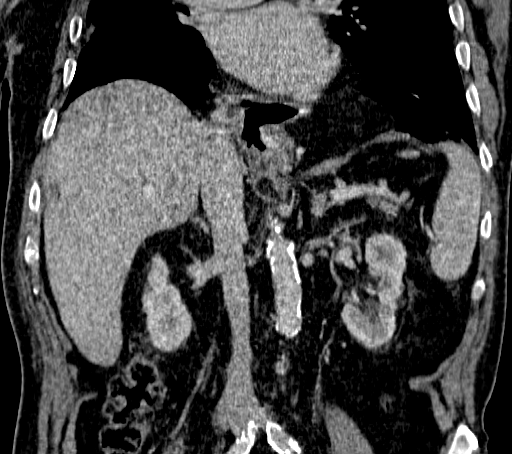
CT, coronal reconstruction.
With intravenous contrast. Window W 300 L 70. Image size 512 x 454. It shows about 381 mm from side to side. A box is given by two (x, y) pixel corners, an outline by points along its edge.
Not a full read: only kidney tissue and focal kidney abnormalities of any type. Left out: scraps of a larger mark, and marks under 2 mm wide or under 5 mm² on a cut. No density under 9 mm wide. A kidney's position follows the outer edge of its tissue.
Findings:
The right renal parenchyma is at (140, 254)-(193, 355). Left kidney tissue: outline (376, 234) (390, 234) (392, 236) (396, 236) (401, 240) (408, 256) (406, 259) (406, 266) (402, 277) (403, 293) (396, 300) (396, 326) (393, 337) (390, 341) (388, 341) (380, 347) (376, 349) (368, 349) (354, 337) (344, 325) (342, 320) (342, 310) (343, 307) (346, 304) (349, 304) (351, 306) (355, 306) (361, 309) (367, 318) (378, 317) (378, 310) (381, 303) (381, 283) (377, 278) (368, 274) (368, 265) (365, 258) (366, 240).
Focal lesion of the right kidney, at (142, 285)-(153, 293); seen only at its margin on this cut. The left kidney has a focal lesion of 9 x 8 mm, lateral part, at (394, 295)-(407, 309).
Summary: two marked focal lesions.